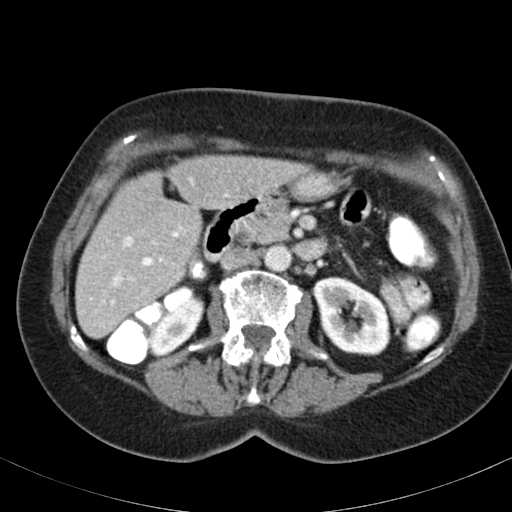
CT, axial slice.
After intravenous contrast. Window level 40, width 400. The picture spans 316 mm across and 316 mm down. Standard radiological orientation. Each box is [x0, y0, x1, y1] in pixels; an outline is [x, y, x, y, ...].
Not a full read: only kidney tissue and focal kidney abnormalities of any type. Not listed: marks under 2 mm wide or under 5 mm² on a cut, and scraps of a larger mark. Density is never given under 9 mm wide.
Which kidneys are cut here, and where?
The right renal parenchyma is at [145, 296, 205, 357], cut through its lower pole. Left kidney [312, 275, 391, 357].
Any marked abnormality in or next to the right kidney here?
No. No focal abnormality is recorded in the right kidney on this cut.
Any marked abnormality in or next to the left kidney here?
No. The left kidney shows no marked focal abnormality here.